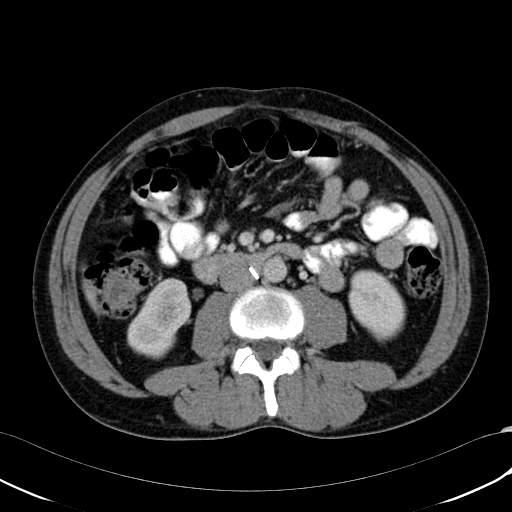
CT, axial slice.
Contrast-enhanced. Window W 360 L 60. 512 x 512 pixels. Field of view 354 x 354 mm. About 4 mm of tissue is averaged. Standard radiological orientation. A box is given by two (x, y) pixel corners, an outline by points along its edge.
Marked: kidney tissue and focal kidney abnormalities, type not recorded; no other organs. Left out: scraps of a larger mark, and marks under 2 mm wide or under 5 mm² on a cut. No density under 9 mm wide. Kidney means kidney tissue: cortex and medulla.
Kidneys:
The right renal parenchyma is at (126, 277)-(193, 358), at the level of its lower pole. Left kidney tissue: (348, 269)-(406, 339), at the level of its lower pole.
No focal abnormality is marked in either kidney on this image.